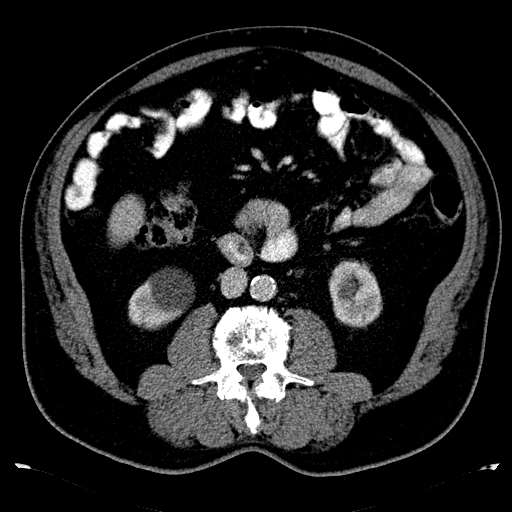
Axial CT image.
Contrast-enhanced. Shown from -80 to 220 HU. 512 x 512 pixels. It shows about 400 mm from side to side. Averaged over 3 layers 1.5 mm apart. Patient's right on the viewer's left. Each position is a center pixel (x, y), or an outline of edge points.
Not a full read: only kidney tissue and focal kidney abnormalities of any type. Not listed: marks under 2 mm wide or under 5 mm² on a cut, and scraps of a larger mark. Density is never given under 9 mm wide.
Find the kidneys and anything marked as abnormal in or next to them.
Right kidney tissue: outline (151, 277) (152, 294) (158, 304) (166, 311) (181, 309) (183, 310) (157, 328) (146, 328) (139, 326) (133, 321) (130, 313) (131, 298) (140, 288) (142, 283), at the level of its lower third. Left kidney tissue: outline (343, 261) (356, 261) (359, 264) (365, 265) (375, 276) (376, 281) (379, 285) (381, 299) (383, 300) (383, 308) (381, 309) (380, 315) (372, 323) (366, 326) (362, 326) (361, 328) (342, 323) (335, 315) (329, 283) (333, 278) (331, 276) (334, 269) (340, 262), at the level of its lower third.
Focal lesion of the right kidney, anteromedial part, 38 mm, outline (165, 267) (181, 269) (190, 275) (195, 287) (195, 300) (194, 303) (188, 308) (165, 311) (158, 305) (154, 299) (151, 291) (152, 278) (157, 272); about 10 HU inside, near water density, hypodense to the adjacent parenchyma (90 HU). The left kidney has a focal lesion of 8 mm, medial part, at center (342, 294).